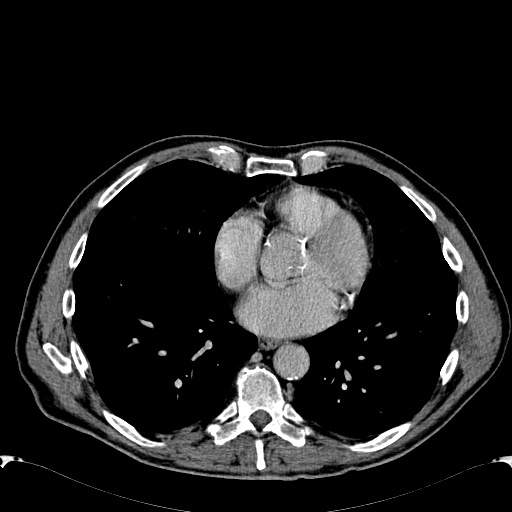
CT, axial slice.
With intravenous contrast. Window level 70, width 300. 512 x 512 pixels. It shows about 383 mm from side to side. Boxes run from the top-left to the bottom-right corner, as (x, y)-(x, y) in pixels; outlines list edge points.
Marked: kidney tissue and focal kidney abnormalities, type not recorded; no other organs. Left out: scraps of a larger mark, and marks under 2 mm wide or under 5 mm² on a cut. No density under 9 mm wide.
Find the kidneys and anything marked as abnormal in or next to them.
The slice lies above the level of the kidneys, by about 8 cm; no kidney tissue is cut.